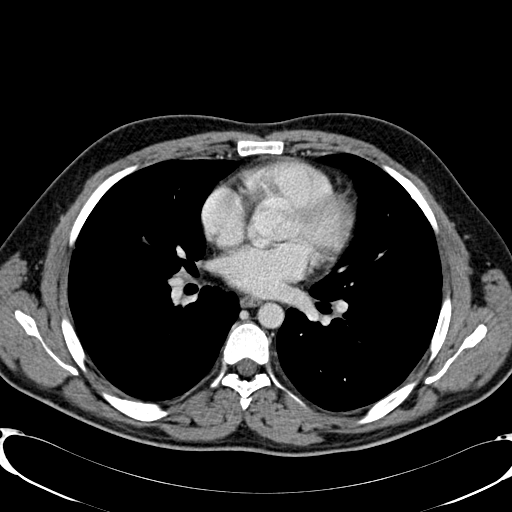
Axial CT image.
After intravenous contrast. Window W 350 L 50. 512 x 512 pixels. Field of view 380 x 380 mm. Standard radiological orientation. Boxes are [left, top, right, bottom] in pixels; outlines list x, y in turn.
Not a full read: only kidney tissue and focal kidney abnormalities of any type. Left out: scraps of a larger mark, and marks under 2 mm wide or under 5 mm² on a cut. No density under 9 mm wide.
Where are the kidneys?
No kidney is on this slice, which lies about 12 cm above the level of the kidneys.
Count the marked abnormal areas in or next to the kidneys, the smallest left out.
None.